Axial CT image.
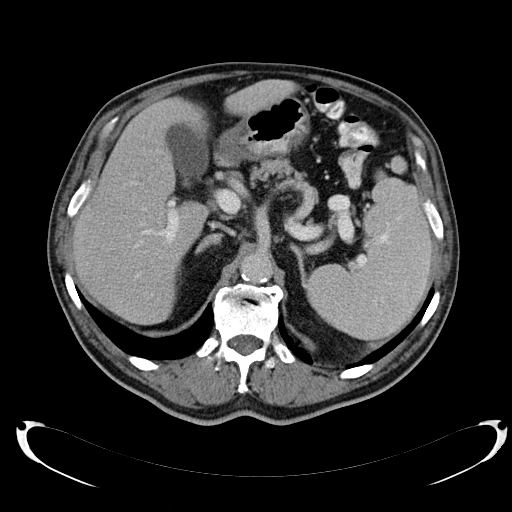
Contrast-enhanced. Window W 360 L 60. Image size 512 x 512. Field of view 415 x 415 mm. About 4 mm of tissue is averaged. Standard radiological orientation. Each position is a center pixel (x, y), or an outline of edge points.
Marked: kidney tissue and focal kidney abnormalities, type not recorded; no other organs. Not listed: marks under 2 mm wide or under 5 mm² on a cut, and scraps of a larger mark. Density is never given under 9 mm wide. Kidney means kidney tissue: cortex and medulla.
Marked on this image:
The slice lies above the level of the kidneys, by less than 3 cm; no kidney tissue is cut.